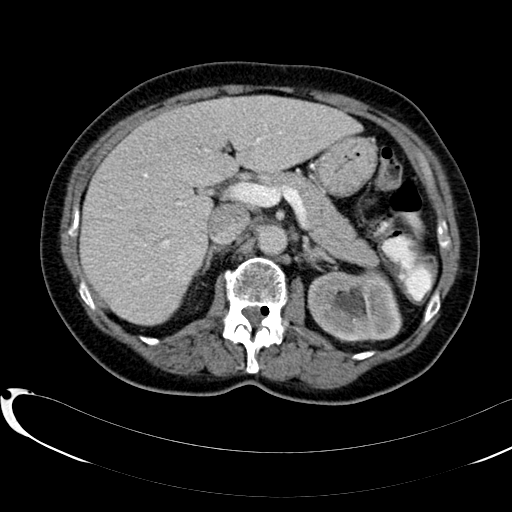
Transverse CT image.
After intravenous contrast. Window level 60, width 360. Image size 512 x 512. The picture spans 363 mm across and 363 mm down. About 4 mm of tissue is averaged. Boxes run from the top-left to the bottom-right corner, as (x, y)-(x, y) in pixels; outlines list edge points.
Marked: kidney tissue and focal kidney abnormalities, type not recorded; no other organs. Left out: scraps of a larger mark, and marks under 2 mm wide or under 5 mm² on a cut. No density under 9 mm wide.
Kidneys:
No right kidney on this image. The left renal parenchyma is at (305, 271)-(403, 343), cut through its upper third.
The left kidney shows no marked abnormality here.